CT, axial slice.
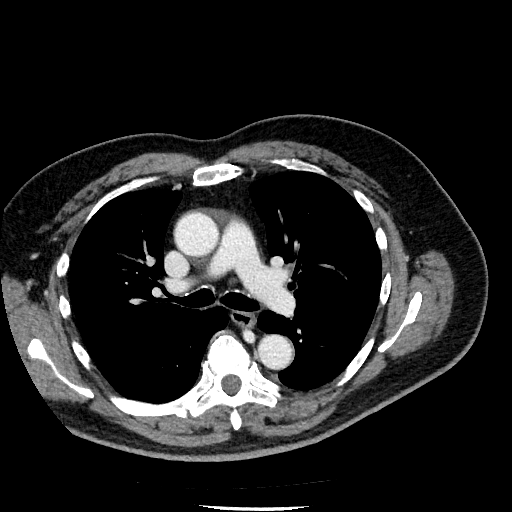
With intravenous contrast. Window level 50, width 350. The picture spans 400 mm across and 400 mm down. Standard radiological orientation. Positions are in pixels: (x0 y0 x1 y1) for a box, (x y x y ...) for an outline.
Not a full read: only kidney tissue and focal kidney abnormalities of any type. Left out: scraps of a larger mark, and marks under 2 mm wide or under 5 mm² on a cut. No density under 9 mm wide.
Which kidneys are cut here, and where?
This slice is about 14 cm above the level of the kidney and shows no kidney.
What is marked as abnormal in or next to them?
None.